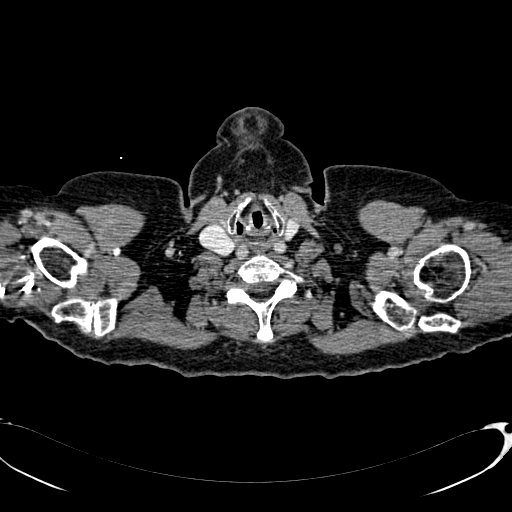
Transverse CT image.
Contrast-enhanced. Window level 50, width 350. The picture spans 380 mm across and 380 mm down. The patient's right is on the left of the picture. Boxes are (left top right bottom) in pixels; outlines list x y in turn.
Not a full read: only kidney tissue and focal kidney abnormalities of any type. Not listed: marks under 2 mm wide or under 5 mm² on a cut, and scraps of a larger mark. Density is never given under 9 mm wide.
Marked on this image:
No kidney is on this slice, which lies about 28 cm above the level of the kidneys.